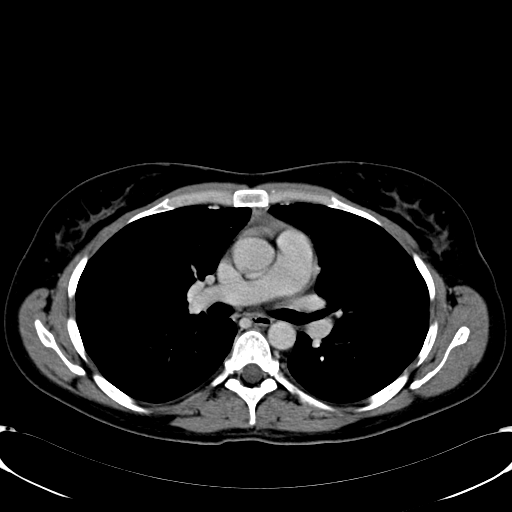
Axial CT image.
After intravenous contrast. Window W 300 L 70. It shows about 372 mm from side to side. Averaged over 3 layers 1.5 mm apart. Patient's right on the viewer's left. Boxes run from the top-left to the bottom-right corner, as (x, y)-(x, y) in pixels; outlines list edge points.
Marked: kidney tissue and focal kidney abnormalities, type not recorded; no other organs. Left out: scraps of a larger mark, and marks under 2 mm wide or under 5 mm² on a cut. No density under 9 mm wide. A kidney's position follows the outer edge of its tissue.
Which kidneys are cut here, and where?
This slice is roughly 12 cm above the level of the kidneys and shows no kidney.
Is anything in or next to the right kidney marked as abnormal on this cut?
No.
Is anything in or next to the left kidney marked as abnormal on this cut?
No.